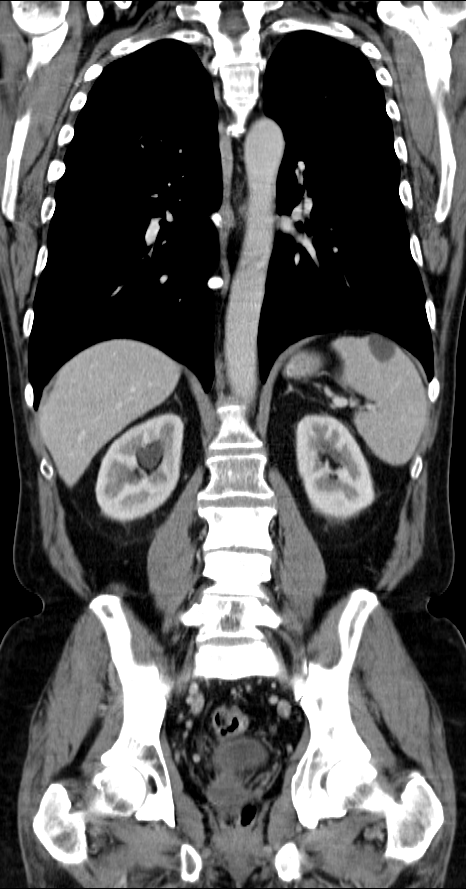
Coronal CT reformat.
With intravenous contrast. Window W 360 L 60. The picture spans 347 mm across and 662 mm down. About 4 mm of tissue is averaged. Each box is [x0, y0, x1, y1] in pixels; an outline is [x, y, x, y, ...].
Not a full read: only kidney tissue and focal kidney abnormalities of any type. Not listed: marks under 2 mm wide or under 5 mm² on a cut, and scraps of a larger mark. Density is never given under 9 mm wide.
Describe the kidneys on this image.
Right kidney [93, 411, 186, 524]. The left renal parenchyma is at [295, 412, 376, 522].
No focal abnormality is marked in either kidney on this image.